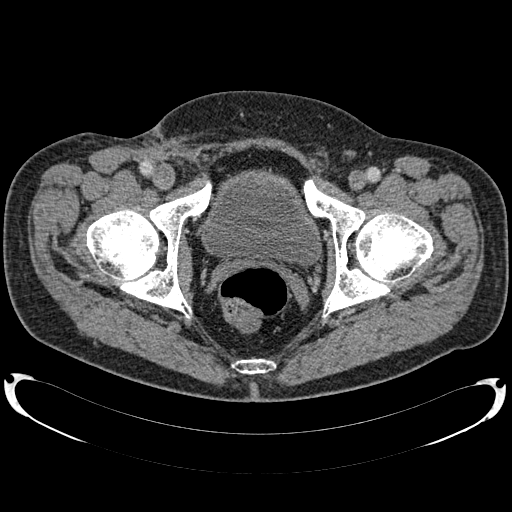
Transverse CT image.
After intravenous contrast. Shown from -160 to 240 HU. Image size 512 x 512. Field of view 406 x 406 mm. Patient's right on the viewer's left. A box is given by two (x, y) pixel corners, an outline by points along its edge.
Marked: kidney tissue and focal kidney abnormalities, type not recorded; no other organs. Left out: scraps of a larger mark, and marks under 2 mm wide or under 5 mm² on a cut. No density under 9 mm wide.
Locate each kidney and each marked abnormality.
No kidney is on this slice, which lies roughly 18 cm below the level of the kidneys.